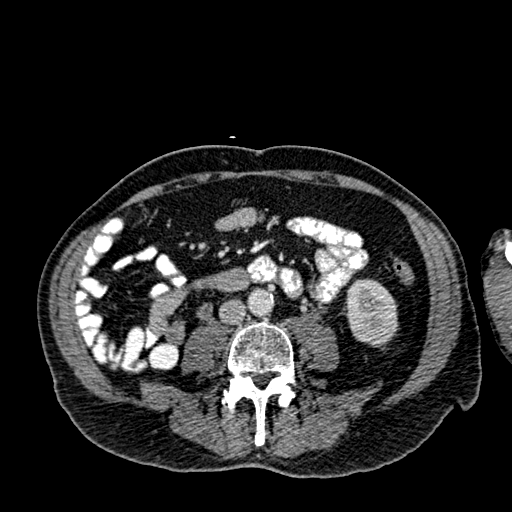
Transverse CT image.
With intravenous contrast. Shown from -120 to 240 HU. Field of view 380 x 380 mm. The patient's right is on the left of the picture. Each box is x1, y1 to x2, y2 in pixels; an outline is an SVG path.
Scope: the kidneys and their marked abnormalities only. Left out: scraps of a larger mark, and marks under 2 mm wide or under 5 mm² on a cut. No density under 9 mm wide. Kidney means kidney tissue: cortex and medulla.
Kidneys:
No right kidney on this image. Left kidney tissue: outline M364 279L375 280L376 282L381 284L391 294L396 303L397 324L399 327L397 328L395 337L385 345L372 346L358 340L356 336L353 334L352 328L350 327L348 318V304L346 303V298L348 297V288L357 280Z; the slice crosses its lower third.
The left kidney shows no marked lesion here.